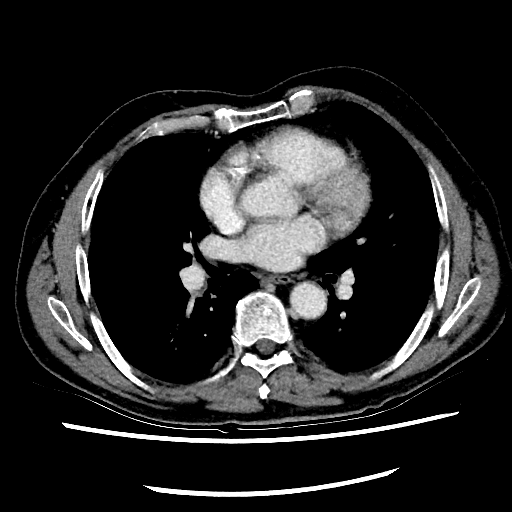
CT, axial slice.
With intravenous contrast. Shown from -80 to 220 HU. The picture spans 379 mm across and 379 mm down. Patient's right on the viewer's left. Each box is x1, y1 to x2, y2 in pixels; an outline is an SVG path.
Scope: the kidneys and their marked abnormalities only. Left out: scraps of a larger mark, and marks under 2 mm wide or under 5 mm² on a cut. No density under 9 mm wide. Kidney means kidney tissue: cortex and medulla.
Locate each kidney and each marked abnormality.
The slice lies above the level of the kidneys, by about 14 cm; no kidney tissue is cut.